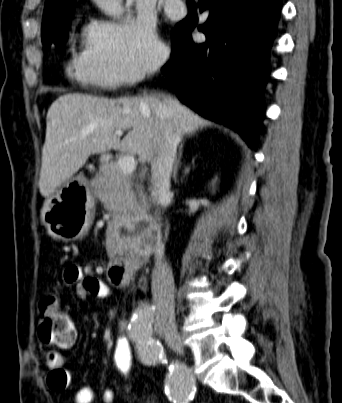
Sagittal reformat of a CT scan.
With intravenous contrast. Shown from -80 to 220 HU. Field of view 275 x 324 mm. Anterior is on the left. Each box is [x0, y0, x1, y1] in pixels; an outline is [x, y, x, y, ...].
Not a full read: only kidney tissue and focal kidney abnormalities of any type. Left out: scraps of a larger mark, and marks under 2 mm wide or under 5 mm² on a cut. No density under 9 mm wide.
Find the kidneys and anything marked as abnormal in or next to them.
On the right, this cut meets only the focal lesion; it joins the kidney tissue on other slices.
[{"finding": "focal lesion", "kidney": "right", "size": "0.9 x 0.5 cm", "location": "[208, 175, 218, 187]"}]